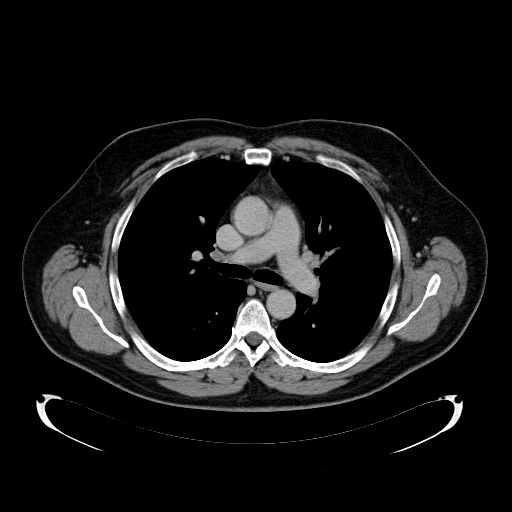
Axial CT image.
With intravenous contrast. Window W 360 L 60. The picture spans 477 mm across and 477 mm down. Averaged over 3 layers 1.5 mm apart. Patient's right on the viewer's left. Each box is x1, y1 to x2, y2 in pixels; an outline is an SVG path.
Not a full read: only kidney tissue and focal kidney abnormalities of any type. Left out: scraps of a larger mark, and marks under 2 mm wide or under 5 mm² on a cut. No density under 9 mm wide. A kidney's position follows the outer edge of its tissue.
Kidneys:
This slice is about 16 cm above the level of the kidneys and shows no kidney.